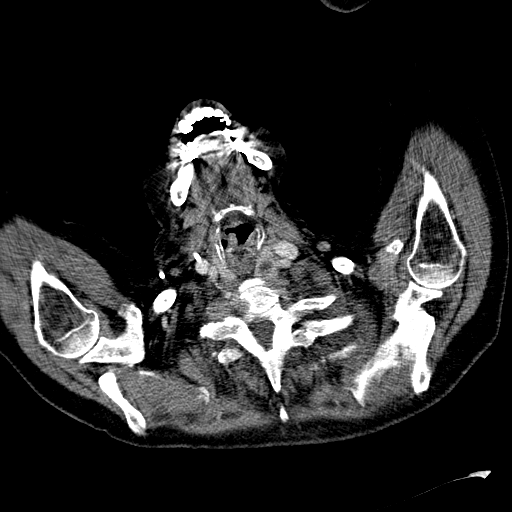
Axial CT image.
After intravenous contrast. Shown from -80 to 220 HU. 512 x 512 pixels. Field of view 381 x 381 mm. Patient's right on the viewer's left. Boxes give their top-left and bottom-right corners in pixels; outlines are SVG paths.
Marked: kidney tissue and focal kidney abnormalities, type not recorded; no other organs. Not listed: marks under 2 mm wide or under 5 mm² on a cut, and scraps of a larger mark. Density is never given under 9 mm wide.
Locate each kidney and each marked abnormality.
This slice is about 21 cm above the level of the kidneys and shows no kidney.